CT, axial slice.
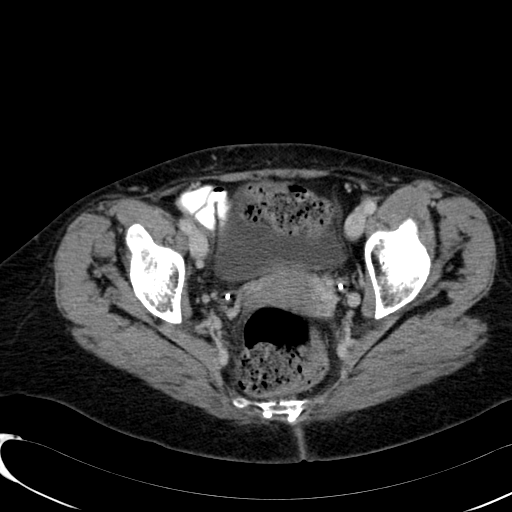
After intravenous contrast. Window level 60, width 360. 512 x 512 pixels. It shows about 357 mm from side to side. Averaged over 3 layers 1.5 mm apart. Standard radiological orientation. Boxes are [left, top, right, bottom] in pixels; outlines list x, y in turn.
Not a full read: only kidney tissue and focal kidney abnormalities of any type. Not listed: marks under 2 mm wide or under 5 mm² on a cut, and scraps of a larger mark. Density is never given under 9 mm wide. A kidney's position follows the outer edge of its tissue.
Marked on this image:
The slice lies below the level of the kidneys, by roughly 14 cm; no kidney tissue is cut.